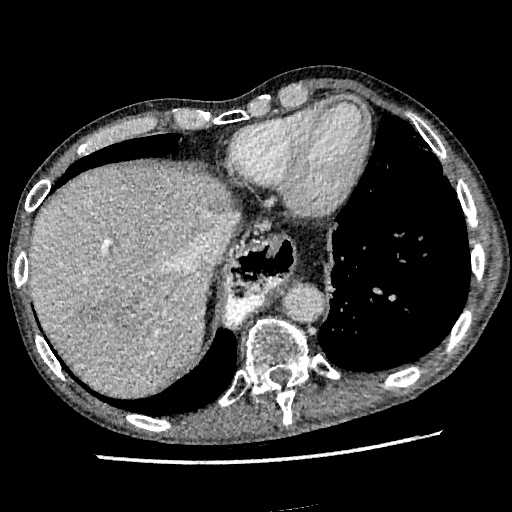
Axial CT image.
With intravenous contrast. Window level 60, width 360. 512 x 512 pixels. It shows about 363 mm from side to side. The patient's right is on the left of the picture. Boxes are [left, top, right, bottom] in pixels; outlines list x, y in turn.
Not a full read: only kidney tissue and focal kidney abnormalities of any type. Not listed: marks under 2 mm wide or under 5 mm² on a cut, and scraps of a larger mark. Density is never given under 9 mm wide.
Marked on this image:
No kidney is on this slice, which lies less than 3 cm above the level of the kidneys.